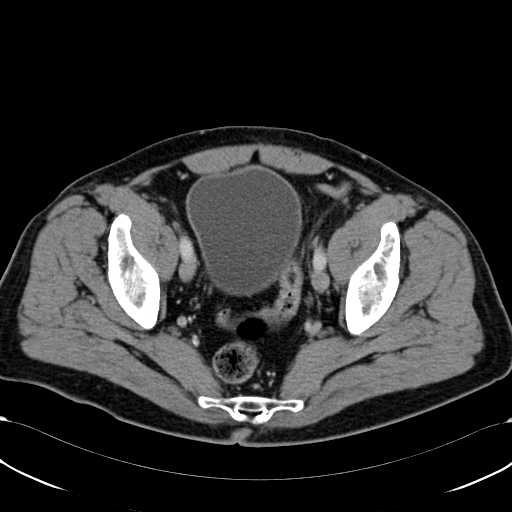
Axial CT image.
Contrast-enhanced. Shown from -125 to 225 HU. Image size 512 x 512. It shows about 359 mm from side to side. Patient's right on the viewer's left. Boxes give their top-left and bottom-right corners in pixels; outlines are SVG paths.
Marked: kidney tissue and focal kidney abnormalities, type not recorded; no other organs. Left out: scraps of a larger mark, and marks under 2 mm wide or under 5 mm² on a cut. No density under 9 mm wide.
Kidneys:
The slice lies below the level of the kidneys, by roughly 12 cm; no kidney tissue is cut.